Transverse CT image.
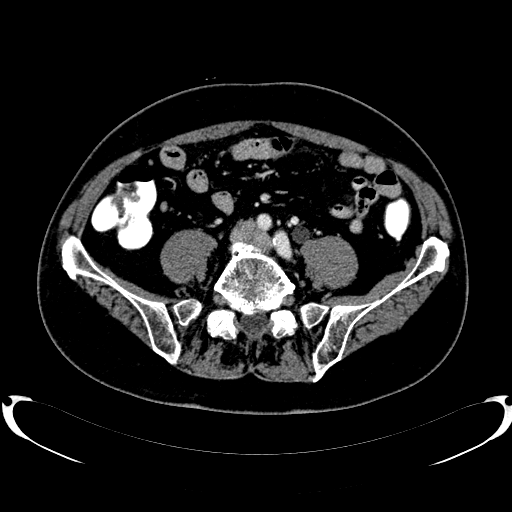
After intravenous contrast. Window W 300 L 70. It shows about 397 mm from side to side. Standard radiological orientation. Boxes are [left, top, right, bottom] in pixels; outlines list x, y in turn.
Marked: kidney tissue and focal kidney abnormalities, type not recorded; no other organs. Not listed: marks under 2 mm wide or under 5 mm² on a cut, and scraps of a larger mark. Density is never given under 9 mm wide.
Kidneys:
No kidney is on this slice, which lies roughly 3 cm below the level of the kidneys.